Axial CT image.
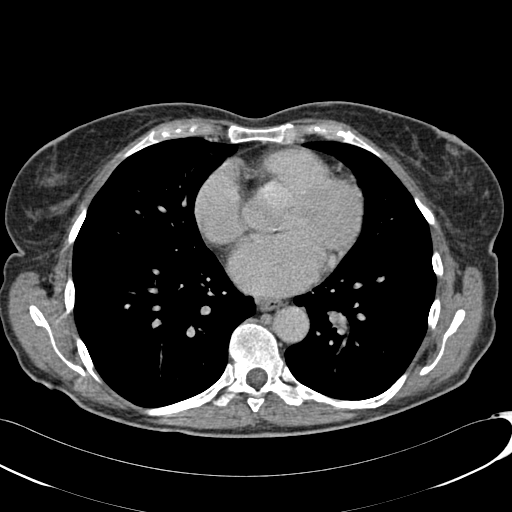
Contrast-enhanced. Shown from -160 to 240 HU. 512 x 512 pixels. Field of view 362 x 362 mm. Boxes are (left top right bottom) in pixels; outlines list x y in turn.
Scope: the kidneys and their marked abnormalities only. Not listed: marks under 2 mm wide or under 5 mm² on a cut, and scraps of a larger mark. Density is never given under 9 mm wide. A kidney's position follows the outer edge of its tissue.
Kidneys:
No kidney is on this slice, which lies about 7 cm above the level of the kidneys.